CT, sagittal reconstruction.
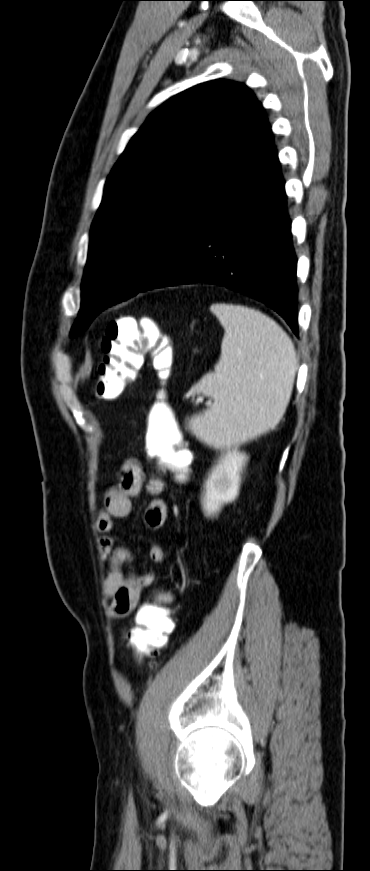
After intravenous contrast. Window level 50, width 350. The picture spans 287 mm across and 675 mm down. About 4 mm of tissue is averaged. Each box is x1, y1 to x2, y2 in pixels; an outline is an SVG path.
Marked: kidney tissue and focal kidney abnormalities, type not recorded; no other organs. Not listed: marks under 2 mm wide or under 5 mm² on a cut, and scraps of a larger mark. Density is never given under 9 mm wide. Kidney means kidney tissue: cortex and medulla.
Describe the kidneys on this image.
Left kidney tissue: outline M230 451H237L239 453L244 454L240 489L238 495L234 501L225 504L215 516H208L203 508V493L206 482L215 462L224 453Z.
The left kidney shows no marked abnormality here.